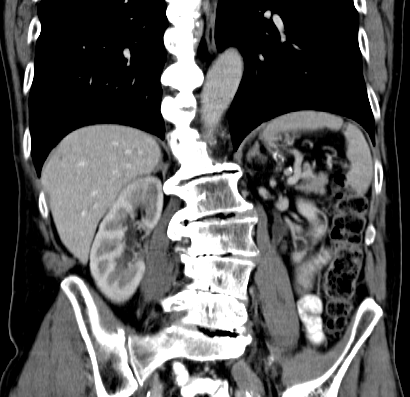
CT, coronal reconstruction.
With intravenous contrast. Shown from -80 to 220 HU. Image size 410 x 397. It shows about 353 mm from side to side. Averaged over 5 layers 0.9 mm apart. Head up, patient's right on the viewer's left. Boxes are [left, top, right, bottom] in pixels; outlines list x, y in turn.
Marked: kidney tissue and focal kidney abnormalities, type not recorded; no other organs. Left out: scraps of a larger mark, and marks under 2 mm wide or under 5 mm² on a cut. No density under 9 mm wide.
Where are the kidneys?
The right renal parenchyma is at [88, 175, 165, 305]. Left kidney tissue: in two parts, outline [297, 252, 302, 252, 306, 255, 307, 263, 311, 274, 311, 279, 309, 282, 302, 281, 298, 277, 295, 271, 295, 268, 297, 266, 294, 263, 293, 256] and outline [298, 199, 306, 199, 314, 203, 319, 212, 317, 215, 317, 219, 315, 221, 309, 221, 299, 213, 297, 208, 297, 200].
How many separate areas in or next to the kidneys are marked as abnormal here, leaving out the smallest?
None to list on this cut.